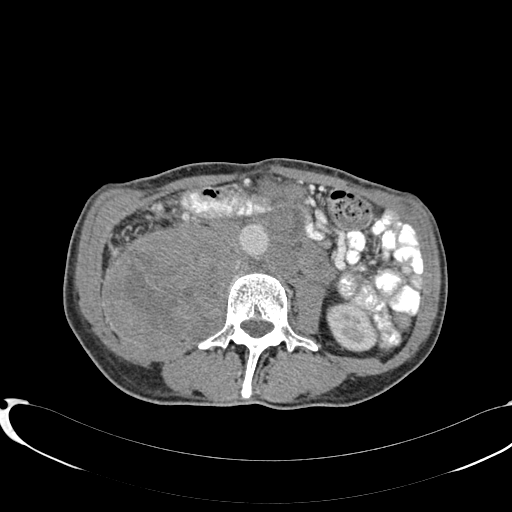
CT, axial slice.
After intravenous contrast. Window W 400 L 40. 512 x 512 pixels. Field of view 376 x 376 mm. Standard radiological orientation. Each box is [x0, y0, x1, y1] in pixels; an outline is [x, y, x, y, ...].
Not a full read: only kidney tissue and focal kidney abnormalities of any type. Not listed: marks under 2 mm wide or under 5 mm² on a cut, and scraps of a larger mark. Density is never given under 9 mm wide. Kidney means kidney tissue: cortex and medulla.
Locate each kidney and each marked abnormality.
The right kidney is not seen on this cut. The left renal parenchyma is at [325, 303, 378, 353]; the slice crosses its lower third.
No focal abnormality is marked in the left kidney on this image.